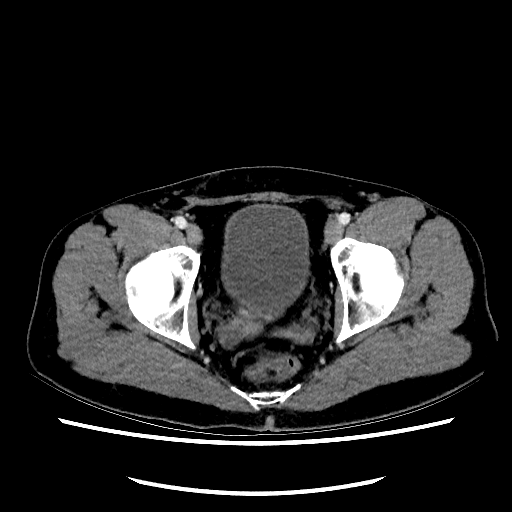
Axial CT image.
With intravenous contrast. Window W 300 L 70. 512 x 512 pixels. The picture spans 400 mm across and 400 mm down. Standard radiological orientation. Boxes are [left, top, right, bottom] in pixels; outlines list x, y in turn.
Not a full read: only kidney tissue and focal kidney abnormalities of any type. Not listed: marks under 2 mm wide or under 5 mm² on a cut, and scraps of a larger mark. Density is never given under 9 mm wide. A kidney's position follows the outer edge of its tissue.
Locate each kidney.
The slice lies below the level of the kidneys, by roughly 17 cm; no kidney tissue is cut.
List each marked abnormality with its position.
None.